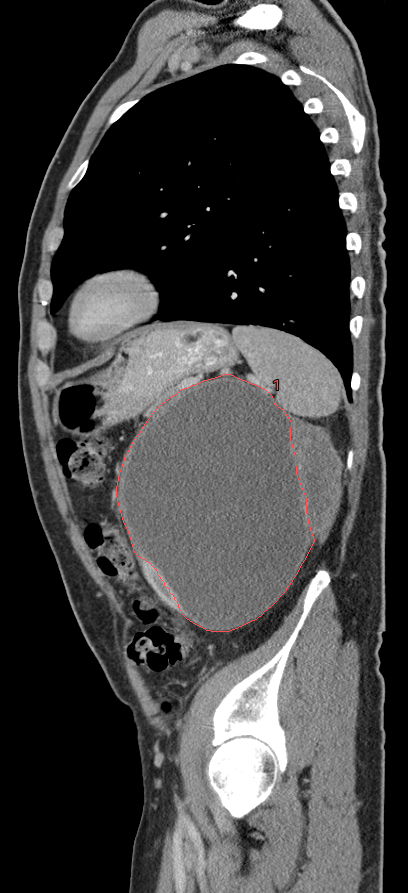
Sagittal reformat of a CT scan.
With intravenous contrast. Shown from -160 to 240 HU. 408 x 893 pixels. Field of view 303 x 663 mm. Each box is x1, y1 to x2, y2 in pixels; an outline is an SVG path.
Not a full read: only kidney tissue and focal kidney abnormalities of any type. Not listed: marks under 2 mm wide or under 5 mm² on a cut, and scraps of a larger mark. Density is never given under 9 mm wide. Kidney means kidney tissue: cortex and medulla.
Left kidney tissue: in two parts, outline M124 523L127 524L130 531L136 552L149 560L159 570V573L165 580L166 584L171 587V591L175 594L176 598L180 603V607L183 610V613L177 611L166 601L140 568L132 550V546L128 538L127 531L125 529Z and outline M285 414L314 425L323 433H326L333 444L335 452L341 460L342 497L339 500L338 506L335 511L334 520L313 543L306 520L305 500L295 476L294 457L289 442L290 423Z.
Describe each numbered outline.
1. 189 mm focal lesion of the left kidney, mean about 15 HU, near water density.